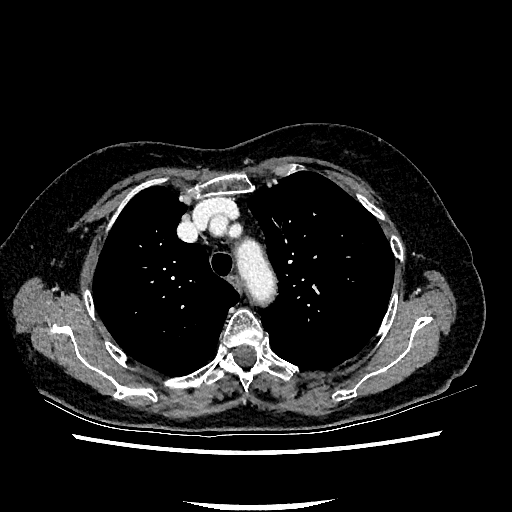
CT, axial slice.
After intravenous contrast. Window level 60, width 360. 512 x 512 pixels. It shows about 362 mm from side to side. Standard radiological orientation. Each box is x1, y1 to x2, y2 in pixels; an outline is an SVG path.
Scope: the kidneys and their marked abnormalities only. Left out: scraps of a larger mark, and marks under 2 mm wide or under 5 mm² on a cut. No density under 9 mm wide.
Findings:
This slice is about 20 cm above the level of the kidneys and shows no kidney.